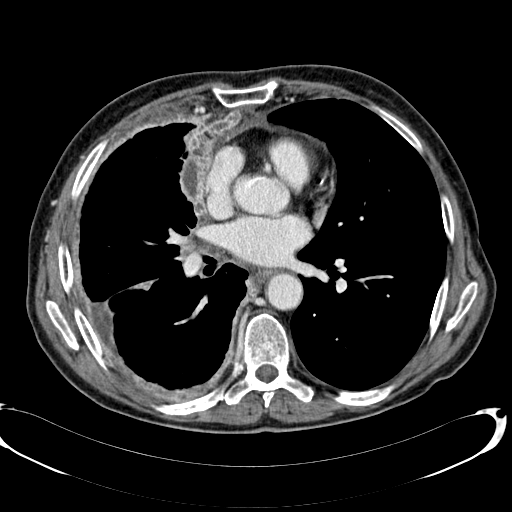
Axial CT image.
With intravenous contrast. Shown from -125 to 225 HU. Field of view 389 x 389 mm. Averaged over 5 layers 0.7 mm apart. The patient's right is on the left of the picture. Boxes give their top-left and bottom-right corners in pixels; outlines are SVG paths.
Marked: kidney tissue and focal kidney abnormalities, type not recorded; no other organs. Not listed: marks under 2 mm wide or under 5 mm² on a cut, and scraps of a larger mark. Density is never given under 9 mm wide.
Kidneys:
No kidney is on this slice, which lies about 12 cm above the level of the kidney.